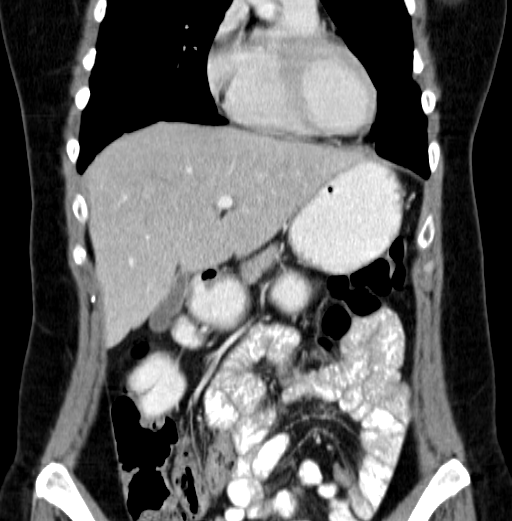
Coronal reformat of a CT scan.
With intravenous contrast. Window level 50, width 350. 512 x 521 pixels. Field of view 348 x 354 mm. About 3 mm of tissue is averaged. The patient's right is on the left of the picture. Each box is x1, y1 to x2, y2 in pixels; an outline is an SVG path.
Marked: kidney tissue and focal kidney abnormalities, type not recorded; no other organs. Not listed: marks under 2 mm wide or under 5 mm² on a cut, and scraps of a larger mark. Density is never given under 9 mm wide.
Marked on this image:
Right kidney tissue: outline M152 357L172 358L186 383L182 397L177 404L161 415L155 417H151L144 413L141 408L139 395L133 385L134 374L144 361Z. The left kidney is not seen on this cut.
No lesion is recorded in the right kidney on this cut.